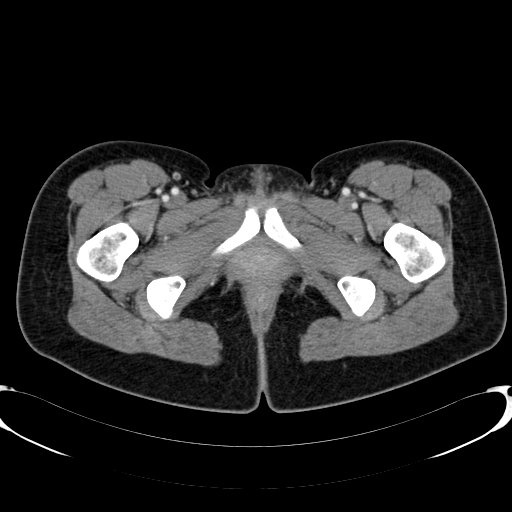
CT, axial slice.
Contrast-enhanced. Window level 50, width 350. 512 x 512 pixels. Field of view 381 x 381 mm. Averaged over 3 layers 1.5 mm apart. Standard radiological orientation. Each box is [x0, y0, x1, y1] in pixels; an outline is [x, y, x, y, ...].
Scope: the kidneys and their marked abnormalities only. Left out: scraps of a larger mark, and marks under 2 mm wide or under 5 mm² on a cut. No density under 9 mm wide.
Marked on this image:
This slice is roughly 19 cm below the level of the kidneys and shows no kidney.